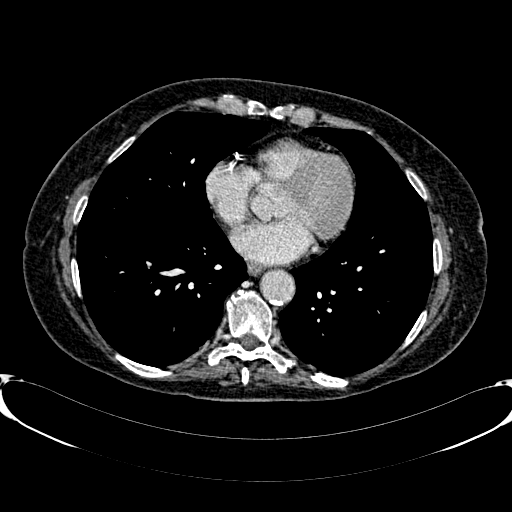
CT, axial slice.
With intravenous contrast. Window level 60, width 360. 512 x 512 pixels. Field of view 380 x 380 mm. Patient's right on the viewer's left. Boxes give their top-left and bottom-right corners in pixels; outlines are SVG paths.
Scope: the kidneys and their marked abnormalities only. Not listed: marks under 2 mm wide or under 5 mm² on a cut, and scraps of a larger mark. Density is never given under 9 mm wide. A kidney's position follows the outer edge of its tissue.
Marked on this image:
The slice lies above the level of the kidney, by about 13 cm; no kidney tissue is cut.